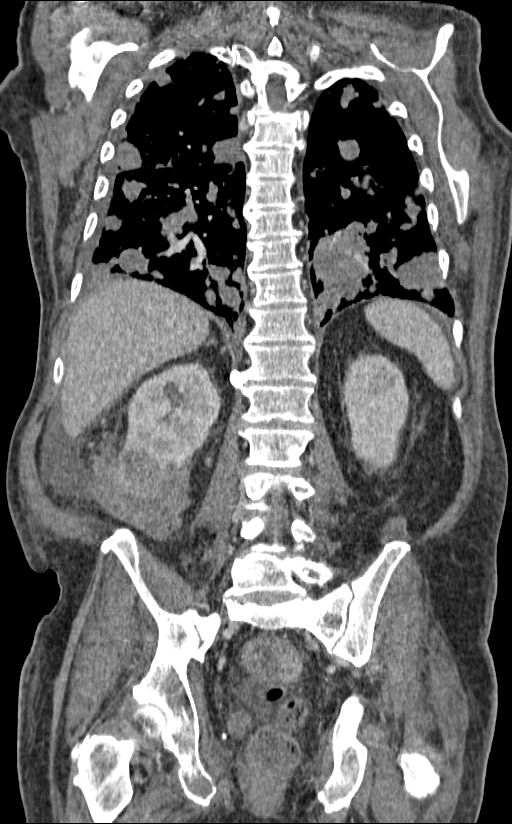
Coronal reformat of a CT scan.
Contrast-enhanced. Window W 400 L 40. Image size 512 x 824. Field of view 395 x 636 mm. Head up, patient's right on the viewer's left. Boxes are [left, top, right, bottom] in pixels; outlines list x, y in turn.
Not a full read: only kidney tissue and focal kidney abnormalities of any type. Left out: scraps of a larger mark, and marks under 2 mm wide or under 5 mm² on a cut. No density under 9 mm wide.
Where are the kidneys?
Right kidney tissue: outline [189, 362, 198, 362, 207, 369, 211, 381, 215, 387, 215, 390, 219, 395, 220, 400, 218, 416, 215, 419, 202, 447, 196, 452, 195, 455, 190, 455, 188, 459, 182, 459, 179, 463, 176, 463, 174, 461, 162, 461, 158, 455, 145, 455, 146, 451, 143, 449, 124, 449, 122, 451, 123, 453, 108, 453, 110, 449, 122, 447, 126, 442, 130, 423, 128, 407, 137, 389, 141, 384, 153, 375, 165, 371, 169, 367, 179, 364, 186, 364]. Left kidney tissue: outline [359, 356, 385, 356, 399, 368, 399, 370, 402, 372, 404, 382, 406, 384, 408, 395, 408, 412, 406, 423, 403, 427, 401, 437, 399, 439, 397, 456, 393, 464, 386, 469, 377, 469, 366, 461, 363, 461, 356, 455, 353, 447, 353, 435, 351, 433, 350, 421, 349, 416, 347, 414, 346, 405, 343, 399, 345, 397, 343, 394, 343, 387, 345, 385, 346, 375, 351, 364].
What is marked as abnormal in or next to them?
- The right kidney has a focal abnormality of 8.7 x 7.9 cm, lateral part, outline [122, 449, 145, 449, 145, 453, 147, 455, 160, 455, 164, 461, 176, 461, 177, 463, 180, 459, 186, 459, 189, 455, 193, 455, 191, 459, 195, 461, 195, 464, 190, 472, 192, 476, 189, 478, 190, 489, 187, 491, 187, 493, 190, 496, 189, 507, 186, 509, 185, 513, 181, 513, 176, 518, 177, 519, 180, 519, 181, 523, 180, 526, 173, 532, 172, 535, 164, 539, 155, 539, 153, 538, 153, 535, 146, 531, 139, 531, 131, 523, 127, 523, 119, 519, 113, 519, 107, 511, 100, 509, 96, 501, 90, 496, 94, 491, 91, 488, 95, 485, 94, 484, 92, 484, 92, 479, 89, 476, 89, 473, 92, 471, 88, 465, 92, 460, 92, 455, 96, 455, 98, 453, 121, 453]; average density 45 HU, hypodense to the adjacent parenchyma (100 HU).
No focal abnormality is marked in the left kidney on this image.